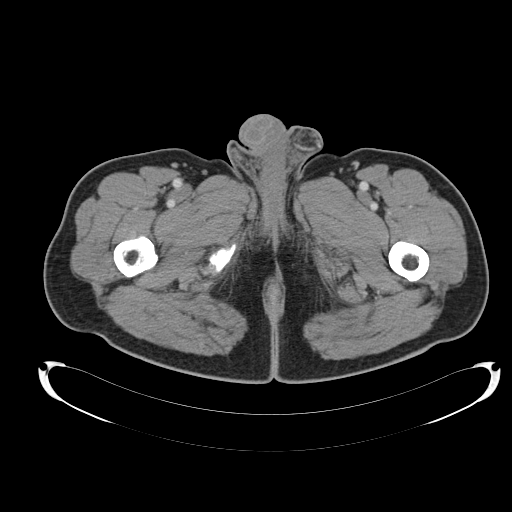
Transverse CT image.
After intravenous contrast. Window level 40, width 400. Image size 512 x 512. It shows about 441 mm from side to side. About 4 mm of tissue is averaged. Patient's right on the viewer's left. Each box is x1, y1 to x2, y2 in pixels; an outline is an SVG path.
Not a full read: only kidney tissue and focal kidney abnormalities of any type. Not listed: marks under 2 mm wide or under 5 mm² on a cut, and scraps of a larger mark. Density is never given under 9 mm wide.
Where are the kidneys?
The slice lies below the level of the kidneys, by roughly 24 cm; no kidney tissue is cut.
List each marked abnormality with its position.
None.